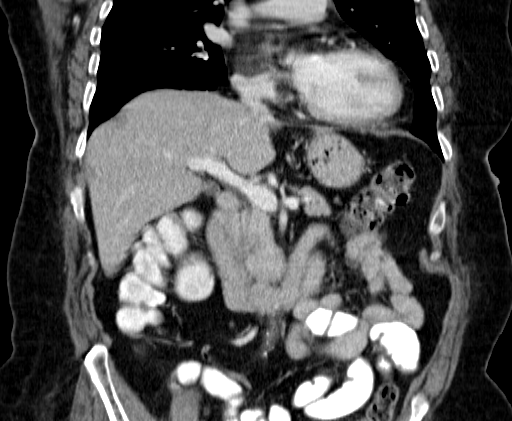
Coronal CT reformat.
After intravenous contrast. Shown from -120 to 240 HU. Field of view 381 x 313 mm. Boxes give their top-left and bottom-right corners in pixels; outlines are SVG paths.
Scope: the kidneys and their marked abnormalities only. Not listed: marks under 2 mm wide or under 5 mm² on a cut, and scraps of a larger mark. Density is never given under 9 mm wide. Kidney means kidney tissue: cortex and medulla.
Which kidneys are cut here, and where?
Right kidney tissue: outline M191 258H196L207 263L213 278V285L210 294L201 302H188L183 300L176 292L177 273L182 266L191 260Z. The left kidney is not seen on this cut.
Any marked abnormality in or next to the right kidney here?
No. The right kidney shows no marked abnormality here.
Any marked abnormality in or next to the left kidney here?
No.